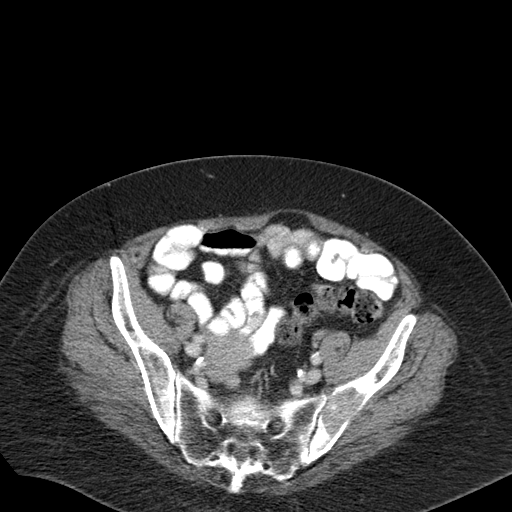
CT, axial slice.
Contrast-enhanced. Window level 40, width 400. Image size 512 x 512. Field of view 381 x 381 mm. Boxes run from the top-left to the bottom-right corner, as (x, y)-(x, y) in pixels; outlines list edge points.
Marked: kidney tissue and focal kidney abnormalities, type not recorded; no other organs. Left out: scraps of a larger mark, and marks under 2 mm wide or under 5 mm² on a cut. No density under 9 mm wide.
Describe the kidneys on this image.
This slice is about 9 cm below the level of the kidneys and shows no kidney.